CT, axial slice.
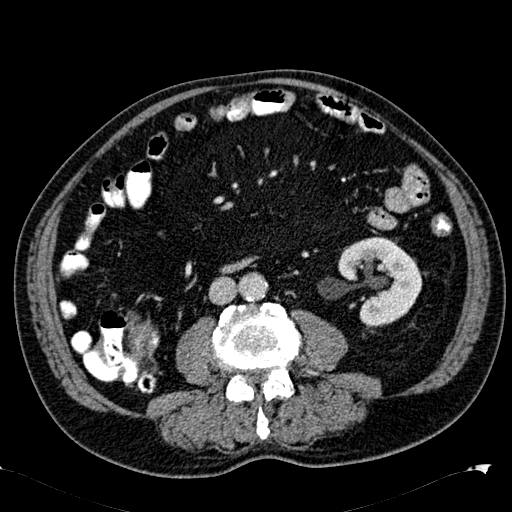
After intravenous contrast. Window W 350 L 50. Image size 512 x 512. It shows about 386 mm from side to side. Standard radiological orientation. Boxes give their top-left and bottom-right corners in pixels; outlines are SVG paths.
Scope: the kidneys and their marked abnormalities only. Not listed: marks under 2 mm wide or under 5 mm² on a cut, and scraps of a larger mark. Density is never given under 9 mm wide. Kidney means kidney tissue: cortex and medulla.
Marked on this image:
The right renal fossa holds no kidney. The left renal parenchyma is at x1=338 y1=235 x2=424 y2=328.
The left kidney shows no marked focal lesion here.